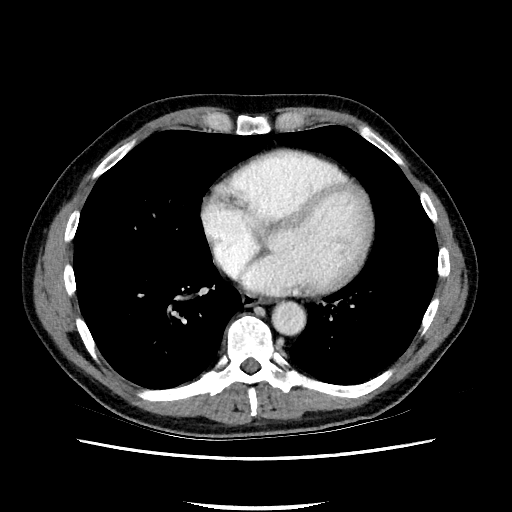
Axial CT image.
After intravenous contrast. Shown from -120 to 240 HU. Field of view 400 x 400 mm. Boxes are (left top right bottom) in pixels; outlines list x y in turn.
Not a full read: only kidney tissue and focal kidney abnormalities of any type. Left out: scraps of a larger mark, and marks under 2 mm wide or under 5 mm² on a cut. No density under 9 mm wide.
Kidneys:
The slice lies above the level of the kidneys, by roughly 9 cm; no kidney tissue is cut.